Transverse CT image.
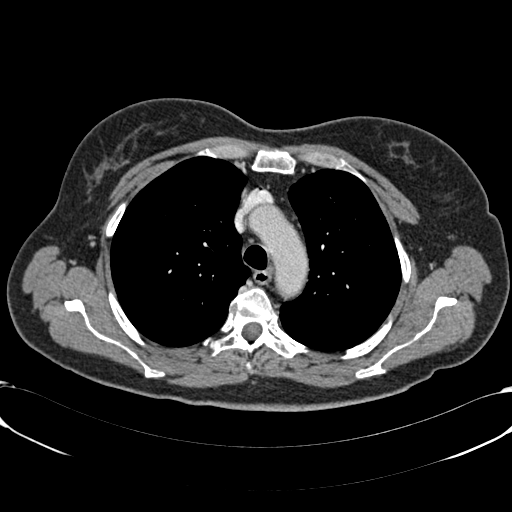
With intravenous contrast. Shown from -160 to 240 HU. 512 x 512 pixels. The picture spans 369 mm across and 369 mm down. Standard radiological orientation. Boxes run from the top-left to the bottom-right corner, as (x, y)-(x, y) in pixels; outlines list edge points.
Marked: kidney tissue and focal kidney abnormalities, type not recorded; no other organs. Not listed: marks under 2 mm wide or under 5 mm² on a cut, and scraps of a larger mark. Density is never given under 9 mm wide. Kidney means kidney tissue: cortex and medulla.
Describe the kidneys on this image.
No kidney is on this slice, which lies about 18 cm above the level of the kidneys.